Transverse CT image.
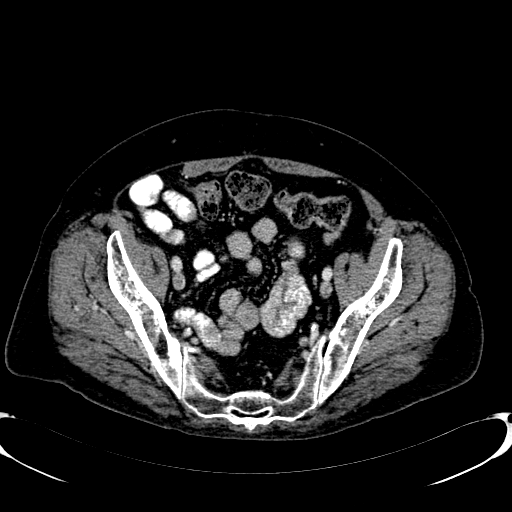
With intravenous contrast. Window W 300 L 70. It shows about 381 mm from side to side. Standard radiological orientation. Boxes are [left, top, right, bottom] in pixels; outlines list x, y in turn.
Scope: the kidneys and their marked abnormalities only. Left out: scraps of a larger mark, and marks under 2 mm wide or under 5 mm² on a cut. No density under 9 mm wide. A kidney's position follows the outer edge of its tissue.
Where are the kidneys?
The slice lies below the level of the kidney, by roughly 8 cm; no kidney tissue is cut.
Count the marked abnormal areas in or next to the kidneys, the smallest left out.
None.